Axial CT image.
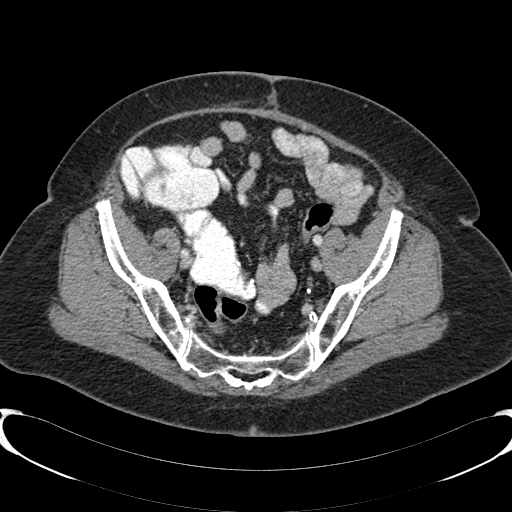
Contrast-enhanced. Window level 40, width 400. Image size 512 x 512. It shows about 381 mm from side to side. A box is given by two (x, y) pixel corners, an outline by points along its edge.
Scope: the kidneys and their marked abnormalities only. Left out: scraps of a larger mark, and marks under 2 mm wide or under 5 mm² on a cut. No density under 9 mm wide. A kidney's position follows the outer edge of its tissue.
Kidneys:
This slice is roughly 10 cm below the level of the kidneys and shows no kidney.